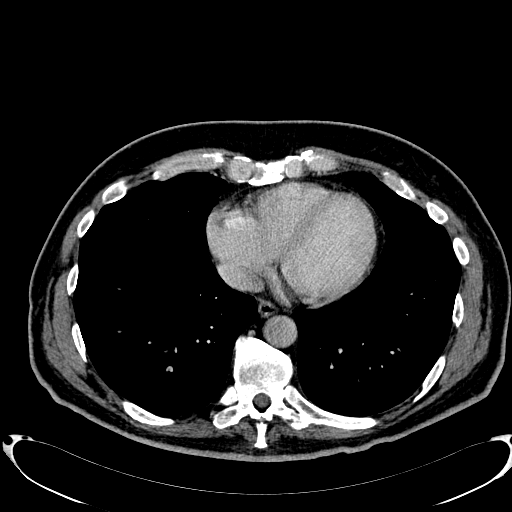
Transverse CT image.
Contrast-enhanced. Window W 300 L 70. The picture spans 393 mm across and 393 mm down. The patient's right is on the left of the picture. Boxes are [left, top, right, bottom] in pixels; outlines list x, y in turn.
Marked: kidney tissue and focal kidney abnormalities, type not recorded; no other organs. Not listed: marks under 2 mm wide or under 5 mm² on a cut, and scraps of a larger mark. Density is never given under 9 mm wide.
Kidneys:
The slice lies above the level of the kidneys, by about 9 cm; no kidney tissue is cut.